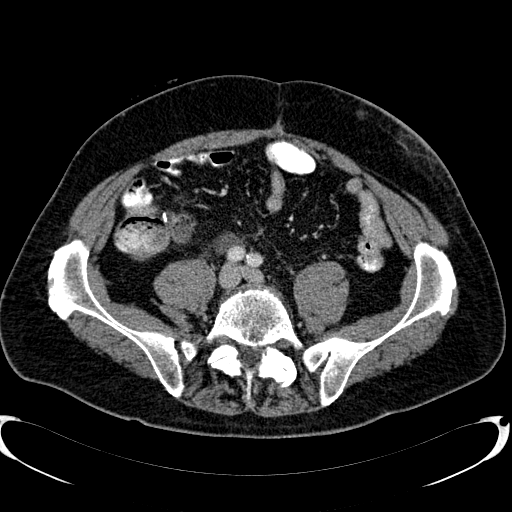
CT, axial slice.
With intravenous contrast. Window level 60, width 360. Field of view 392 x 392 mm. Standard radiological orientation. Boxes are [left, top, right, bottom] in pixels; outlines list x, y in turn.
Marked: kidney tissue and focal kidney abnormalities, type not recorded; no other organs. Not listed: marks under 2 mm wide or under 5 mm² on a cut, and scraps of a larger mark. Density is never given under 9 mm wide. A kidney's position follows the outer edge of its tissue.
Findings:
The slice lies below the level of the kidneys, by about 3 cm; no kidney tissue is cut.